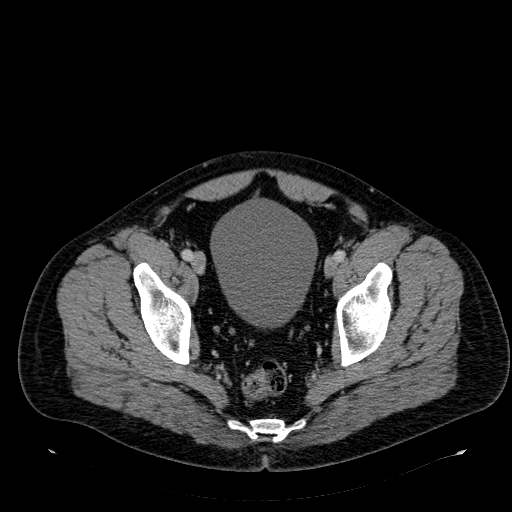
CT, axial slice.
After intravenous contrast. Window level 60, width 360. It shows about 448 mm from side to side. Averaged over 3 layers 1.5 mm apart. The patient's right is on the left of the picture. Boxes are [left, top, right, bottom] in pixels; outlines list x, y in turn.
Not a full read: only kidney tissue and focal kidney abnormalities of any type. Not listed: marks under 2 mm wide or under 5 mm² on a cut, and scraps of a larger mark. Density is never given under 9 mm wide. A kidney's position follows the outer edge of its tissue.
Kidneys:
This slice is about 17 cm below the level of the kidneys and shows no kidney.